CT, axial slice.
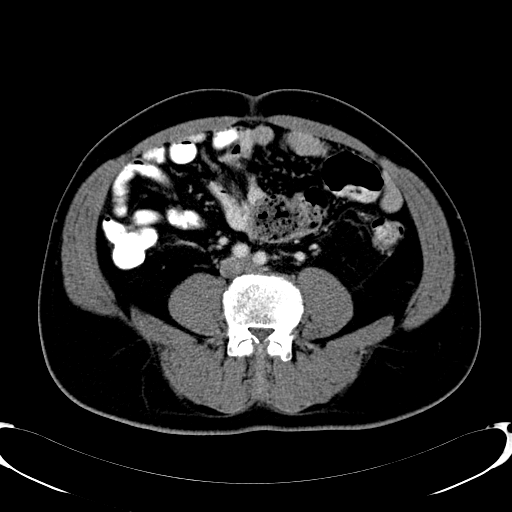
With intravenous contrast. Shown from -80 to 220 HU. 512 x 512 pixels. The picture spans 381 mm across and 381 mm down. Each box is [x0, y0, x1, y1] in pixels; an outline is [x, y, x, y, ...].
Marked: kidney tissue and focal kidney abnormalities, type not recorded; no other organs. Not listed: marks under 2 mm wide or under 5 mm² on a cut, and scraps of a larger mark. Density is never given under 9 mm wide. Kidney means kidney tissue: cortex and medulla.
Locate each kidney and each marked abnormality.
This slice is roughly 3 cm below the level of the kidneys and shows no kidney.